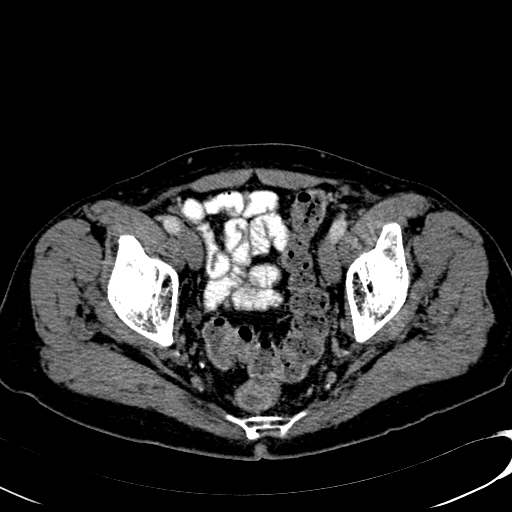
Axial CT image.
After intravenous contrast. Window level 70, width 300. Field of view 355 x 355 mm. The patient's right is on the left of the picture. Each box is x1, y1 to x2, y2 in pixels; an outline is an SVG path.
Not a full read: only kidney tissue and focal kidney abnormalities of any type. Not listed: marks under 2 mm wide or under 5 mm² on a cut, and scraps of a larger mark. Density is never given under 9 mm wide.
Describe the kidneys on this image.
This slice is about 13 cm below the level of the kidneys and shows no kidney.